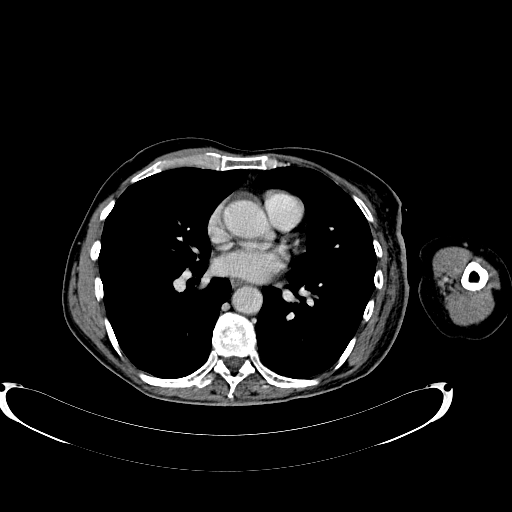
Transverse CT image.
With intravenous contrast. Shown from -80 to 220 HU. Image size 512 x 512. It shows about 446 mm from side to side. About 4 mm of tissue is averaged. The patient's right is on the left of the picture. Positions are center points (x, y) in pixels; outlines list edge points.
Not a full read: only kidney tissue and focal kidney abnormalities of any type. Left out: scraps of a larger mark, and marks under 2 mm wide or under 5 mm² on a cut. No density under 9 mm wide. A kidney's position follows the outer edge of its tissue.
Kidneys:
The slice lies above the level of the kidneys, by about 13 cm; no kidney tissue is cut.